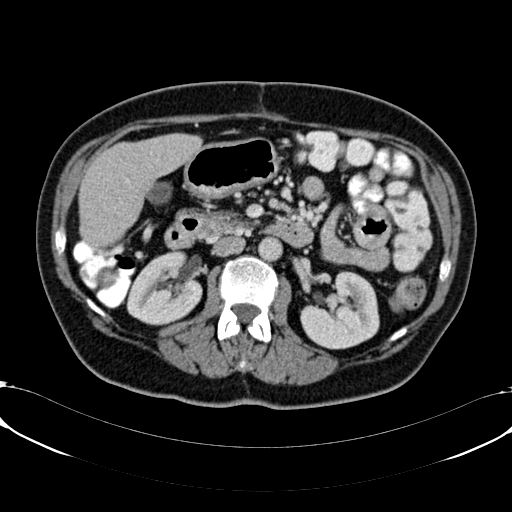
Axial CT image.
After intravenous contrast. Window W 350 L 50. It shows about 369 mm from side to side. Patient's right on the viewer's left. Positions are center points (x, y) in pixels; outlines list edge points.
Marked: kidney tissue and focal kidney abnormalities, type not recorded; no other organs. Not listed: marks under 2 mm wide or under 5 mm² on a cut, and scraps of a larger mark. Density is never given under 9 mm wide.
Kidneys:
Right kidney tissue: outline (175, 252) (184, 253) (186, 260) (183, 264) (182, 261) (181, 261) (181, 265) (179, 265) (177, 268) (177, 274) (171, 276) (162, 274) (160, 276) (160, 279) (156, 285) (157, 290) (158, 291) (161, 289) (168, 289) (172, 294) (172, 298) (173, 299) (182, 293) (184, 281) (198, 281) (203, 288) (203, 297) (201, 301) (188, 315) (174, 323) (169, 323) (165, 325) (151, 325) (144, 323) (138, 319) (135, 319) (127, 311) (127, 300) (134, 280) (141, 270) (150, 261) (164, 254), cut through its interpolar region. Left kidney tissue: outline (340, 272) (357, 273) (373, 286) (377, 301) (380, 326) (374, 337) (357, 346) (347, 349) (330, 350) (310, 340) (302, 326) (301, 312) (306, 305) (312, 305) (315, 307) (319, 307) (320, 310) (325, 309) (328, 314) (333, 317) (336, 314) (336, 310) (340, 306) (351, 308) (354, 311) (357, 308) (353, 301) (348, 296) (345, 299) (338, 296) (338, 288) (338, 287) (336, 290) (335, 277), cut through its interpolar region.
No focal abnormality is marked in either kidney on this image.